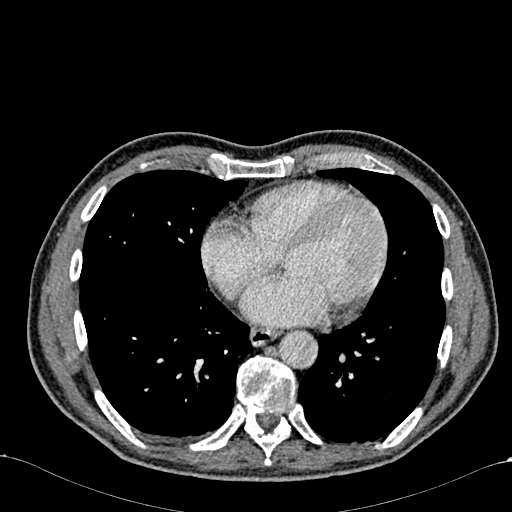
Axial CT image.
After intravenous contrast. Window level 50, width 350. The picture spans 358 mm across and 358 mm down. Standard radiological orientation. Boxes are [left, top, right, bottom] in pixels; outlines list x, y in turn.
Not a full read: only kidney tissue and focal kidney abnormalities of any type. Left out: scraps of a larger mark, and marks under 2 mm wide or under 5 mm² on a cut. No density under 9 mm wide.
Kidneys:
The slice lies above the level of the kidney, by roughly 10 cm; no kidney tissue is cut.